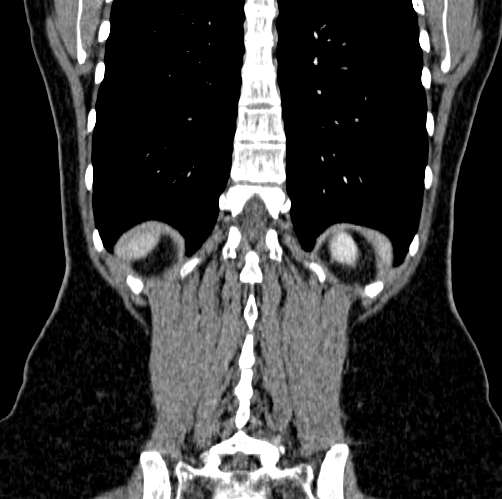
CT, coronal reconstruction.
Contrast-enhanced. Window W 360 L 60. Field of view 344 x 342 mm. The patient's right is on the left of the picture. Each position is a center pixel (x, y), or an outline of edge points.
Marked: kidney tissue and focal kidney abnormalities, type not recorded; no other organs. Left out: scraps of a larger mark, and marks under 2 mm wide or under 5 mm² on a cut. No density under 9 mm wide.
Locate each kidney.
No right kidney on this image. Left kidney tissue: outline (340, 234) (344, 234) (351, 238) (357, 245) (357, 256) (355, 259) (355, 262) (353, 263) (346, 263) (341, 260) (336, 260) (334, 258) (332, 258) (330, 255) (329, 252) (330, 243) (335, 236) (338, 236).
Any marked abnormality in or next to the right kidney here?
No.
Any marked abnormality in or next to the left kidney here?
No. No focal abnormality is recorded in the left kidney on this cut.